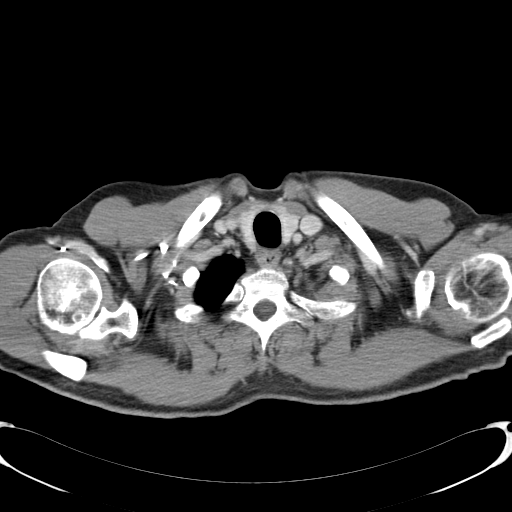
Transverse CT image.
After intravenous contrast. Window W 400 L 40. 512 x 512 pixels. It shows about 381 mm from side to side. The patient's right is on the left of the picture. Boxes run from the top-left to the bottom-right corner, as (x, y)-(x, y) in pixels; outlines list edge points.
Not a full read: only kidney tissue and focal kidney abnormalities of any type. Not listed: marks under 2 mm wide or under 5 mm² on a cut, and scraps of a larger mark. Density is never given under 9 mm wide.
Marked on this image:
No kidney is on this slice, which lies about 27 cm above the level of the kidneys.